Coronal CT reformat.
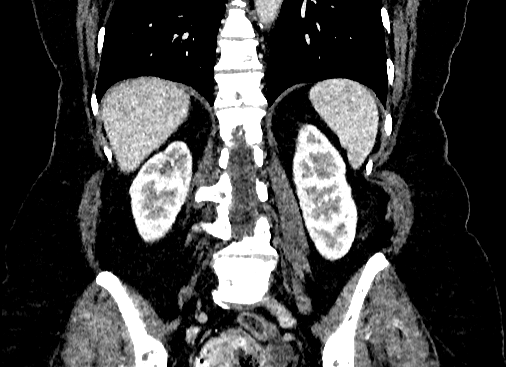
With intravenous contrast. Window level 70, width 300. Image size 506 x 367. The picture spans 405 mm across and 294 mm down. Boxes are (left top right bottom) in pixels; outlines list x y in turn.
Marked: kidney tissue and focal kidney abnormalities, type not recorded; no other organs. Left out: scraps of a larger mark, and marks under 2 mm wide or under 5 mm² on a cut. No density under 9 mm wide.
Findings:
Right kidney (128 139 194 244). Left kidney tissue: (291 123 359 263).
No focal abnormality is marked in either kidney on this image.